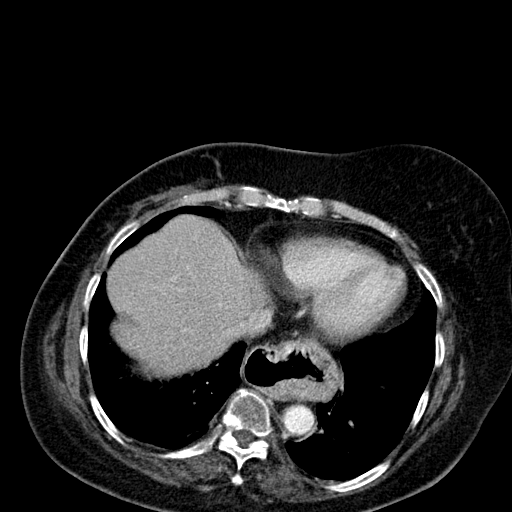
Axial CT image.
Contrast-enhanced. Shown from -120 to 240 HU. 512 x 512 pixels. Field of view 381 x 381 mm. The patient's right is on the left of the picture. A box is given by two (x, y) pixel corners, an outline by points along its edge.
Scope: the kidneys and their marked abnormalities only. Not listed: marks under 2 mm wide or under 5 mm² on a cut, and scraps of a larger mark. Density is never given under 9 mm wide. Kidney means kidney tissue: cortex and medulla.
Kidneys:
The slice lies above the level of the kidneys, by roughly 4 cm; no kidney tissue is cut.